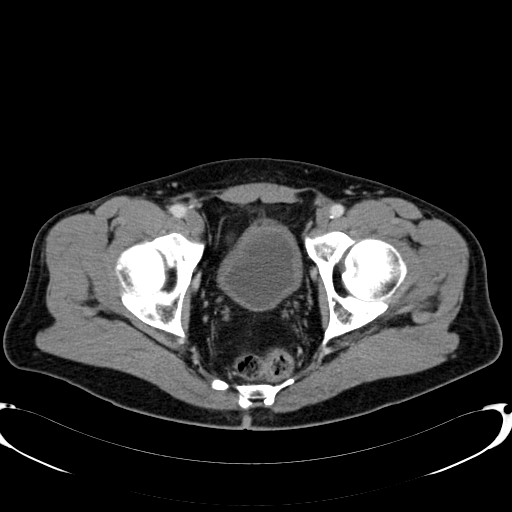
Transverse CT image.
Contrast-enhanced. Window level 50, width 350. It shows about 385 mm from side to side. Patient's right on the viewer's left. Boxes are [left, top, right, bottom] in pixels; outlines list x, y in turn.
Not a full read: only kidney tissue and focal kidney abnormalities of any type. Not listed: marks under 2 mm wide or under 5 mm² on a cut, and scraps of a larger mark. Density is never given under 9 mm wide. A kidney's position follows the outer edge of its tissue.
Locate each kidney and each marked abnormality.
This slice is roughly 15 cm below the level of the kidneys and shows no kidney.